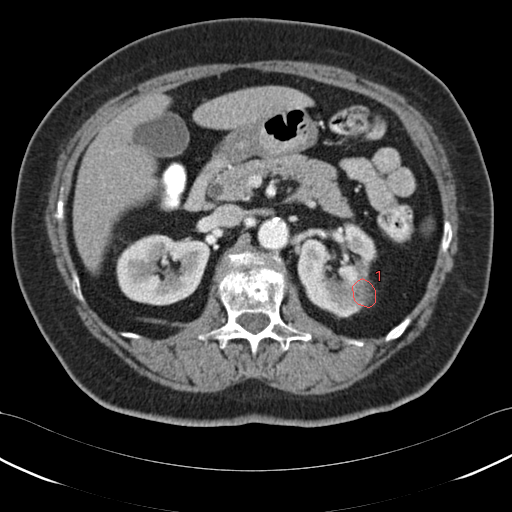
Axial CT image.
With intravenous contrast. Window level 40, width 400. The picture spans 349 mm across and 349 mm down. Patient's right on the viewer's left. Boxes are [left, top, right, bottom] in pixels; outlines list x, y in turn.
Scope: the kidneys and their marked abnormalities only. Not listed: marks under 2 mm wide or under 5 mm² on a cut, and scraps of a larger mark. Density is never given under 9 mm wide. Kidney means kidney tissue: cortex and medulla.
Right kidney tissue: [115, 234, 212, 307]. Left kidney tissue: outline [349, 224, 354, 224, 373, 241, 374, 248, 376, 249, 376, 255, 374, 256, 373, 260, 370, 262, 370, 266, 368, 267, 368, 280, 363, 280, 354, 287, 356, 300, 359, 303, 364, 304, 364, 307, 361, 309, 361, 311, 357, 312, 351, 317, 339, 317, 333, 314, 332, 312, 317, 307, 308, 298, 307, 291, 305, 290, 304, 286, 301, 283, 301, 280, 299, 279, 298, 249, 307, 239, 314, 239, 315, 241, 320, 242, 321, 244, 326, 246, 327, 251, 329, 252, 329, 257, 325, 258, 325, 260, 322, 261, 324, 263, 322, 263, 326, 265, 327, 278, 334, 280, 335, 282, 339, 282, 342, 279, 342, 277, 340, 276, 340, 268, 354, 266, 354, 265, 350, 265, 353, 263, 352, 261, 356, 260, 355, 258, 359, 257, 358, 253, 349, 248, 349, 245, 351, 244, 346, 242, 345, 229, 346, 226, 348, 226].
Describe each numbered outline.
1. The left kidney has a focal lesion of 18 mm, posterolateral part, average density 35 HU, lower than the kidney tissue beside it (about 90 HU).